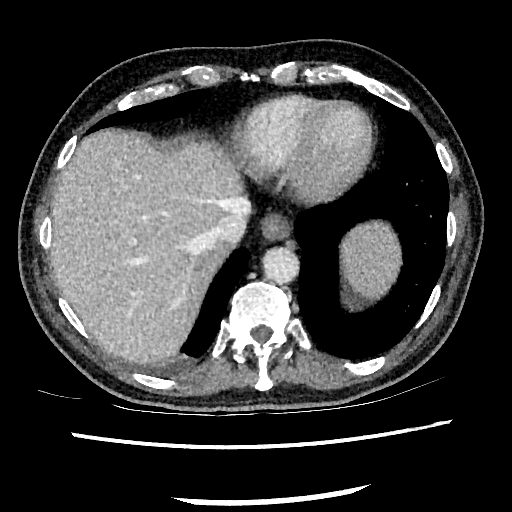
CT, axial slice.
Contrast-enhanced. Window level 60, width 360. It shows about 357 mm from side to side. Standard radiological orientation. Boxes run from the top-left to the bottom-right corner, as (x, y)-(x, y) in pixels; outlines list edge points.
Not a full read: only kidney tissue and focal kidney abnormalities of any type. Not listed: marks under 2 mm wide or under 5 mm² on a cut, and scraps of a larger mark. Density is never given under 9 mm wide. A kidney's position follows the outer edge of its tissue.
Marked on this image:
The slice lies above the level of the kidneys, by about 4 cm; no kidney tissue is cut.